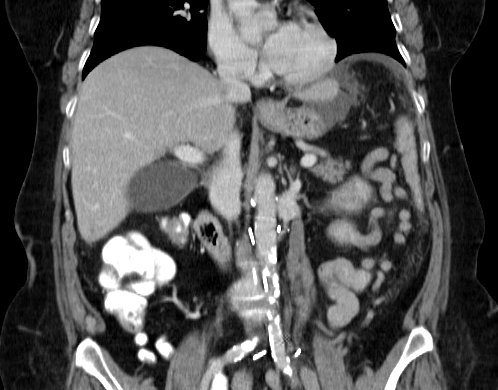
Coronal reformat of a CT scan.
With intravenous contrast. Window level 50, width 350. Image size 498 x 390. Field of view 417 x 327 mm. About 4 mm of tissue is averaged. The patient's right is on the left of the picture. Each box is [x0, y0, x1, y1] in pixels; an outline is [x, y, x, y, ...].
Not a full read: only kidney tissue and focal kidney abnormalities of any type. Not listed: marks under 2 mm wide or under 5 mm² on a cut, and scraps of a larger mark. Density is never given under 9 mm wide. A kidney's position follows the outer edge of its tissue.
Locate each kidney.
No right kidney on this image. Left kidney tissue: outline [334, 222, 349, 222, 354, 226, 356, 233, 352, 243, 338, 243, 329, 236, 329, 228].
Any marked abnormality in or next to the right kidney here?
No.
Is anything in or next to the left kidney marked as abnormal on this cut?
No. The left kidney shows no marked abnormality here.